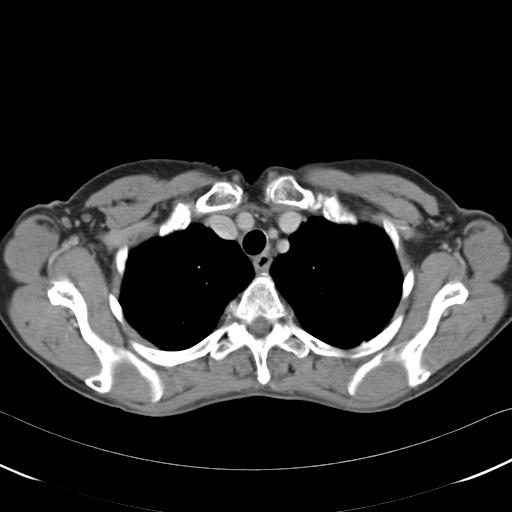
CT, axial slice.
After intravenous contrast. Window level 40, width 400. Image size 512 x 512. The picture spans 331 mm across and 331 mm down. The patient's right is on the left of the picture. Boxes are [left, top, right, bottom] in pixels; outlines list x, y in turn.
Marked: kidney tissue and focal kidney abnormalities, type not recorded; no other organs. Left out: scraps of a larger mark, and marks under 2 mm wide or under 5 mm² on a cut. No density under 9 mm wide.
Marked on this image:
This slice is about 21 cm above the level of the kidneys and shows no kidney.